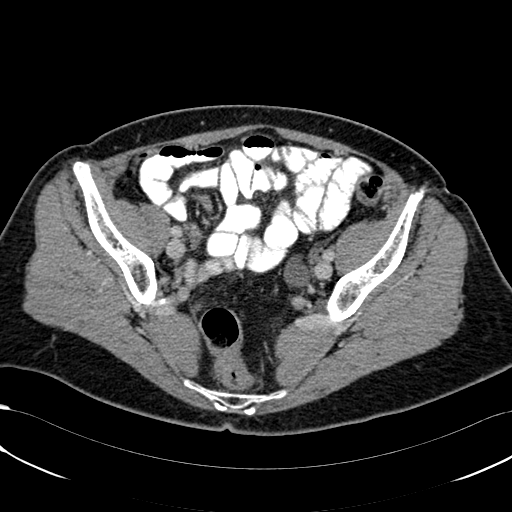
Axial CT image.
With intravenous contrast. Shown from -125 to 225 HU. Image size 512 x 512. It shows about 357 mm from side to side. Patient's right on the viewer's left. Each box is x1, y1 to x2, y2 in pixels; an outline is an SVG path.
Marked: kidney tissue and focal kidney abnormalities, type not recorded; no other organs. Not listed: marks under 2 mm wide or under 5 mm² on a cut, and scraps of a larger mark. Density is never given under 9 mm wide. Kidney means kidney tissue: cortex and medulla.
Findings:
No kidney is on this slice, which lies about 7 cm below the level of the kidneys.